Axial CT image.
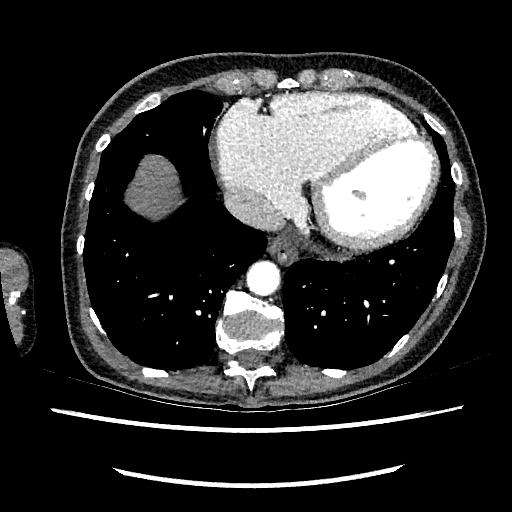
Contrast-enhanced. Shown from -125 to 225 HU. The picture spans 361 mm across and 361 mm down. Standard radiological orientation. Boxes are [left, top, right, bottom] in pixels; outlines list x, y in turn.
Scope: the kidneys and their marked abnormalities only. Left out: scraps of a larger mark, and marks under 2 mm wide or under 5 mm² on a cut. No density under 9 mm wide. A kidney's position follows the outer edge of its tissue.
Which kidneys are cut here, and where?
No kidney is on this slice, which lies less than 3 cm above the level of the kidneys.
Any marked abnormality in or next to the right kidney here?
No.
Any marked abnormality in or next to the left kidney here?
No.